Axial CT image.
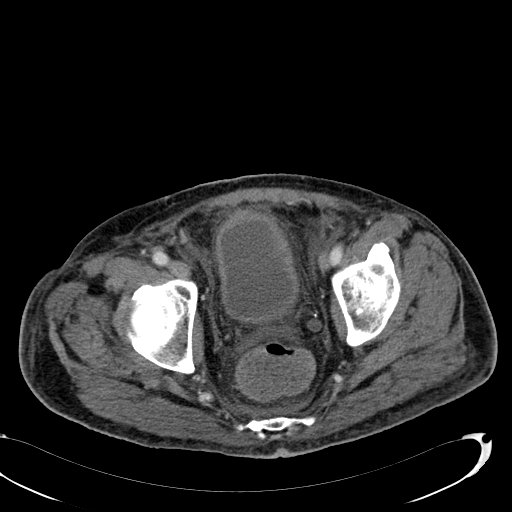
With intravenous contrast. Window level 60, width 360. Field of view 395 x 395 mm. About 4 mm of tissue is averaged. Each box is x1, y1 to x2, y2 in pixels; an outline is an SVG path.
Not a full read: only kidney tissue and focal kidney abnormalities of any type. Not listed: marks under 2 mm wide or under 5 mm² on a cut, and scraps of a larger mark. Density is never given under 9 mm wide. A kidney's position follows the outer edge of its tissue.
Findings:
This slice is roughly 10 cm below the level of the kidneys and shows no kidney.